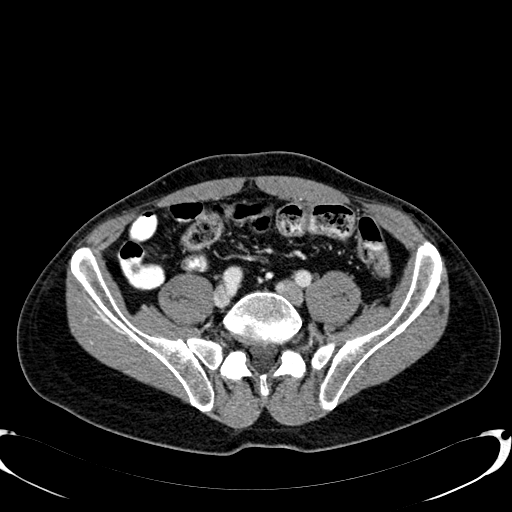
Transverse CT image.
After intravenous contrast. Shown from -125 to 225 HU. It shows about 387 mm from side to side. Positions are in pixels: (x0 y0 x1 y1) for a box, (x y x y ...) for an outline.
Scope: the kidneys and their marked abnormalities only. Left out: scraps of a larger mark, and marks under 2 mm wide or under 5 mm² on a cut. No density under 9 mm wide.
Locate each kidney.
The slice lies below the level of the kidney, by about 11 cm; no kidney tissue is cut.
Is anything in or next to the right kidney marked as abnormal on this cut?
No.
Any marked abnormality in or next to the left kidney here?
No.